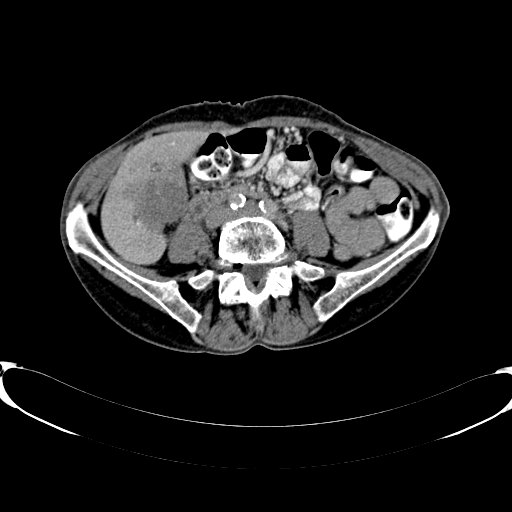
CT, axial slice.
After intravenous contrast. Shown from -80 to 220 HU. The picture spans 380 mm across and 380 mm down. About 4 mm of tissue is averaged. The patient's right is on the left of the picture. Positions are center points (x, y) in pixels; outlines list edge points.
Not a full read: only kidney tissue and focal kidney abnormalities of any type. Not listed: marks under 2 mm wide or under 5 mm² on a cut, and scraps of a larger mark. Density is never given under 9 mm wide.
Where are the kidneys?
The slice lies below the level of the kidneys, by less than 3 cm; no kidney tissue is cut.
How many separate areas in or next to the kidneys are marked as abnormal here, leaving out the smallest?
None.